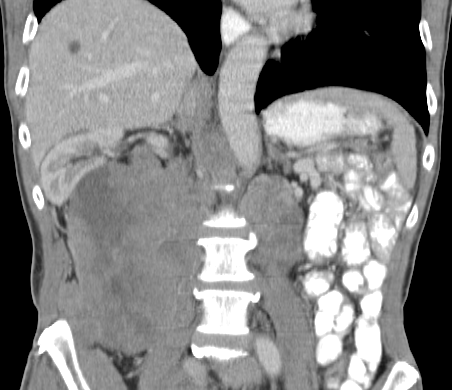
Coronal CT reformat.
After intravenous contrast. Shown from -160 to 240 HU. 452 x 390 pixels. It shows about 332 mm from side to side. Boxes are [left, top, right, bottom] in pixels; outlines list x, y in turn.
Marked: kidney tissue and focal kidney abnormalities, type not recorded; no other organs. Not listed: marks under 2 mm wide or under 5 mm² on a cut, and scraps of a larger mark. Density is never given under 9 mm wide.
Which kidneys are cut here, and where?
Right kidney tissue: [38, 124, 124, 207]. No left kidney on this image.
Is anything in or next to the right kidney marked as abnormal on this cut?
No. No focal lesion is recorded in the right kidney on this cut.
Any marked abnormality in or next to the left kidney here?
No.